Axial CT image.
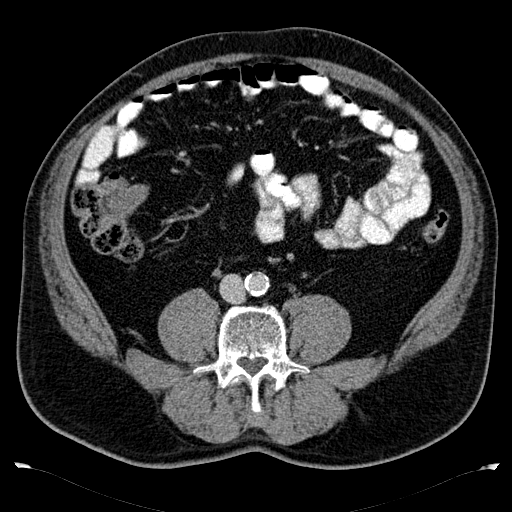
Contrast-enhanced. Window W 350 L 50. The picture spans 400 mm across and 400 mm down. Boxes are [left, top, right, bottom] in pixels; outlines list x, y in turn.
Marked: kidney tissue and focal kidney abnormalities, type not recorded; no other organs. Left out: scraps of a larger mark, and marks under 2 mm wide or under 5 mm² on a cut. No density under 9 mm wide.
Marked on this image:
No kidney is on this slice, which lies less than 3 cm below the level of the kidneys.